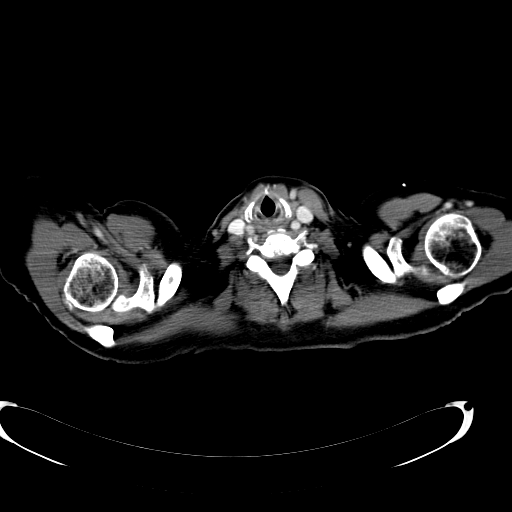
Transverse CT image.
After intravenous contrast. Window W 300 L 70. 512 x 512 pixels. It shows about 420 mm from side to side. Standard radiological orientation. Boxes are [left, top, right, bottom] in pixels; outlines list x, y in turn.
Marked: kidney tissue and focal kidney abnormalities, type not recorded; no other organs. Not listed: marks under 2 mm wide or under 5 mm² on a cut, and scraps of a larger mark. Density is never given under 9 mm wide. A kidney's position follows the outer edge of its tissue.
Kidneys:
No kidney is on this slice, which lies roughly 27 cm above the level of the kidneys.